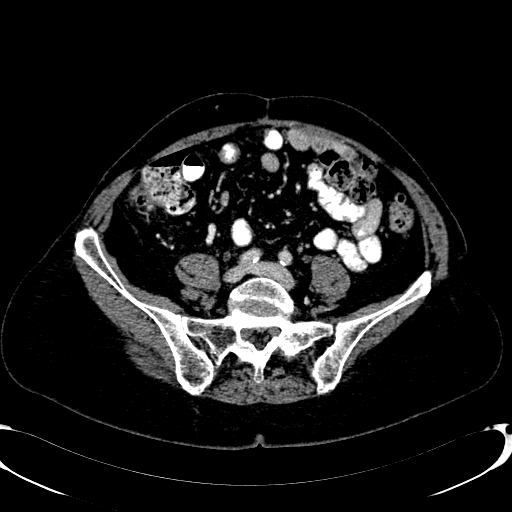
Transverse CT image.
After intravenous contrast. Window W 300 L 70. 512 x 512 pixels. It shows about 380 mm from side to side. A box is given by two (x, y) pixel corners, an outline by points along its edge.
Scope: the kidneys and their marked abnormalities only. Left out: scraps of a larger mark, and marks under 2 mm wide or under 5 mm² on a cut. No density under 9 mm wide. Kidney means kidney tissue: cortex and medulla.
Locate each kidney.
No kidney is on this slice, which lies about 5 cm below the level of the kidneys.
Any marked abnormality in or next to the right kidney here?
No.
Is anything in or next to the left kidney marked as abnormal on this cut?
No.